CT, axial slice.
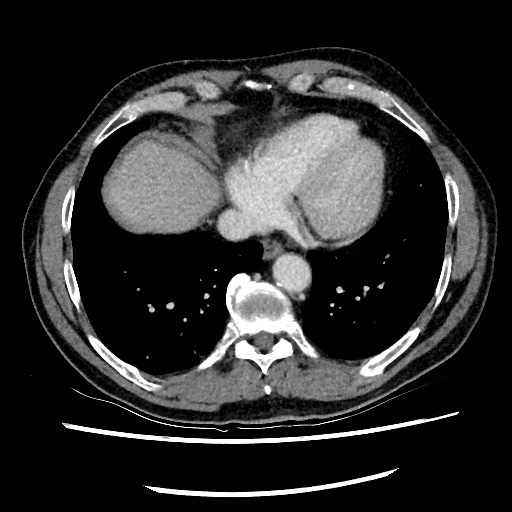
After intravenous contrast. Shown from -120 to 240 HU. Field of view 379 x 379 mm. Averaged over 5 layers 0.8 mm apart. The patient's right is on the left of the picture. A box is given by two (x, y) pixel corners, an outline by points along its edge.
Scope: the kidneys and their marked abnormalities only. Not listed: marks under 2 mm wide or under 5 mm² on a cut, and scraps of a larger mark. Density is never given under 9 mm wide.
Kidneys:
No kidney is on this slice, which lies about 8 cm above the level of the kidneys.